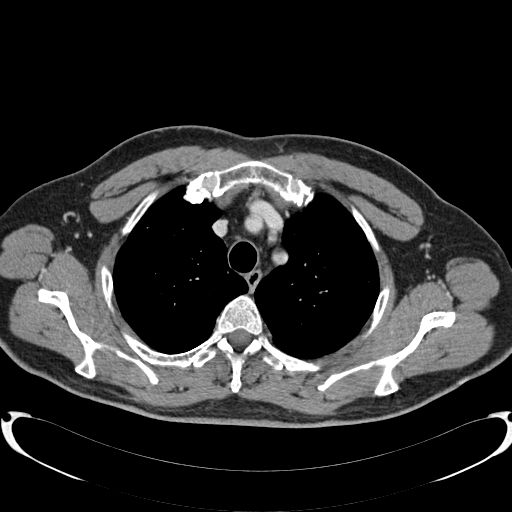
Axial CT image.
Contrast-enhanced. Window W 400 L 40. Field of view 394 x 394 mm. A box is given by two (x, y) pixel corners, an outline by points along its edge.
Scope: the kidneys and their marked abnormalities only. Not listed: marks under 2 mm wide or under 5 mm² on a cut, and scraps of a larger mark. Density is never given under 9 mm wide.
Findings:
This slice is roughly 21 cm above the level of the kidneys and shows no kidney.